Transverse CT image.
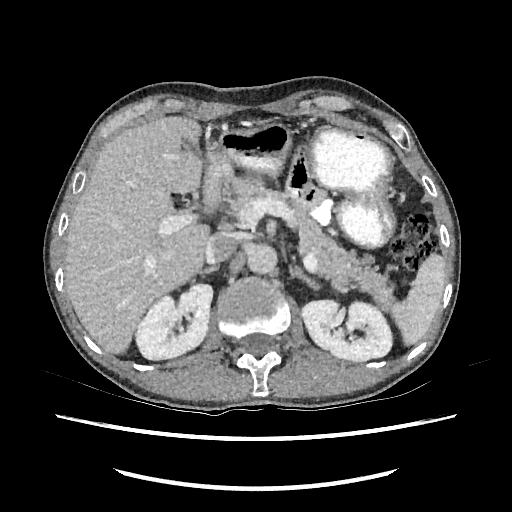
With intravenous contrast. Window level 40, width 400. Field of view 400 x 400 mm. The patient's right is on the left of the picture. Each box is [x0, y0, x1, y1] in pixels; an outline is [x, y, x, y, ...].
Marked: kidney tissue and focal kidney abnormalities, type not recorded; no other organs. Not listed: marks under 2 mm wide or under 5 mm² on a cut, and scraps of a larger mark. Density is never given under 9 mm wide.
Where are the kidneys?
Right kidney tissue: outline [200, 284, 209, 285, 213, 289, 209, 309, 209, 325, 202, 343, 182, 355, 170, 359, 163, 359, 162, 361, 152, 361, 144, 359, 145, 357, 137, 346, 137, 332, 140, 322, 147, 315, 152, 306, 163, 297, 171, 297, 173, 299, 174, 309, 177, 313, 180, 314, 178, 317, 168, 320, 165, 323, 164, 332, 167, 337, 178, 336, 188, 329, 193, 318, 193, 313, 191, 311, 190, 311, 187, 314, 181, 313, 181, 299, 190, 288]. Left kidney tissue: outline [319, 299, 333, 299, 333, 301, 336, 301, 338, 303, 338, 308, 334, 315, 327, 320, 327, 325, 337, 338, 344, 340, 348, 343, 355, 343, 360, 341, 365, 337, 367, 333, 367, 329, 363, 325, 353, 324, 348, 321, 349, 304, 351, 307, 354, 302, 361, 302, 378, 311, 387, 323, 389, 331, 393, 338, 393, 344, 389, 352, 381, 358, 372, 358, 372, 360, 342, 360, 345, 359, 338, 358, 331, 351, 327, 350, 318, 344, 313, 339, 310, 330, 304, 322, 303, 309, 307, 304].
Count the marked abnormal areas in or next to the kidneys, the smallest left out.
None.
No focal abnormality is marked in either kidney on this image.